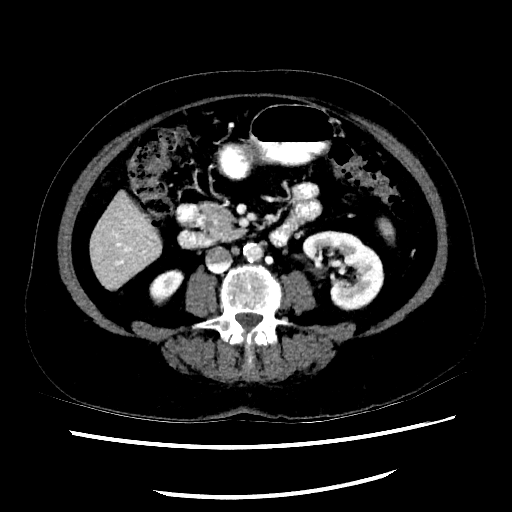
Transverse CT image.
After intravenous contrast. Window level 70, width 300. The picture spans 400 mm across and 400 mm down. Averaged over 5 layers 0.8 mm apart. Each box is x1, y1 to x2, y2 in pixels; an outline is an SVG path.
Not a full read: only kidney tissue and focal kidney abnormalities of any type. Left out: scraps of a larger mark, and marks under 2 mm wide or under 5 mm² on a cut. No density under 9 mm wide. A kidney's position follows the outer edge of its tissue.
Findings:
Right kidney tissue: outline M174 270H179L184 274L185 278L182 284L179 289L173 295L165 300L157 301L151 296V286L158 277Z, cut through its lower third. Left kidney tissue: outline M319 232H337L349 234L374 250L379 259H381L383 265V285H381L378 292L370 302L358 307H341L334 301L331 295V290L337 286H353L358 280L357 272L353 267L348 266L344 262V255L333 248L326 247L314 257H310L305 253L303 244L306 239L315 233Z, at the level of its middle third.
No abnormality is recorded in either kidney on this cut.